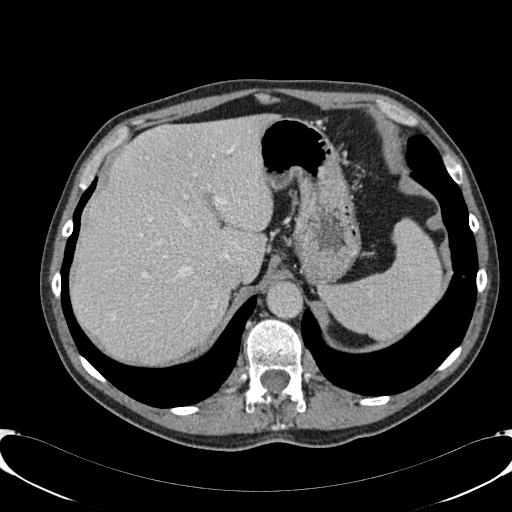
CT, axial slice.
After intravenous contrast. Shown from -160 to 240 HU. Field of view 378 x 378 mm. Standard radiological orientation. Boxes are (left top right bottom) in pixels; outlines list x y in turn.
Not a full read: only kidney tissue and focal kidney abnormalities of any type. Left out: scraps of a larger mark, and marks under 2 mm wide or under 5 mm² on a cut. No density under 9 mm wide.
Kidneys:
The slice lies above the level of the kidney, by roughly 3 cm; no kidney tissue is cut.